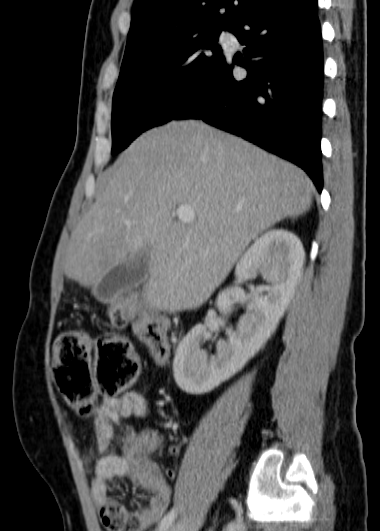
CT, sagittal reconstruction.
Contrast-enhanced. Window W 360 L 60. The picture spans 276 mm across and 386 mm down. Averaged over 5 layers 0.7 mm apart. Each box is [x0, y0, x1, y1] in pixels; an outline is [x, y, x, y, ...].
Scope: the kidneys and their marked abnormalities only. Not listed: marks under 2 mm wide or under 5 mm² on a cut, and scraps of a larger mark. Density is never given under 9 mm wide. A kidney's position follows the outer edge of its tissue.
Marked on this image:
Right kidney [171, 227, 308, 396].
The right kidney shows no marked abnormality here.